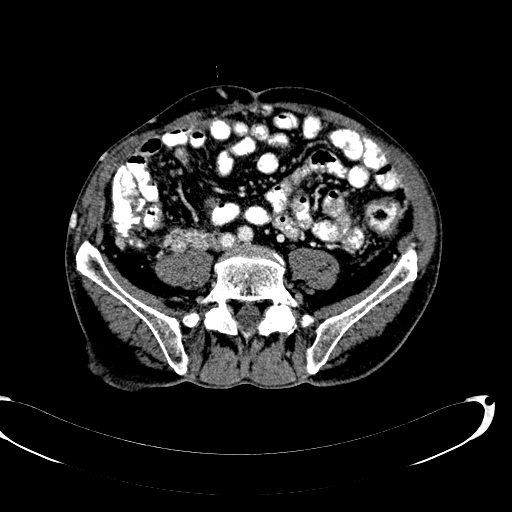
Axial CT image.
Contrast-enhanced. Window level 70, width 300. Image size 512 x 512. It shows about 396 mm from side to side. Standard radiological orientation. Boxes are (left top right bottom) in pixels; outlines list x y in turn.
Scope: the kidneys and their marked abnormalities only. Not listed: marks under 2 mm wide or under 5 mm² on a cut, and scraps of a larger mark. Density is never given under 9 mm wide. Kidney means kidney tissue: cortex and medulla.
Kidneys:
This slice is about 4 cm below the level of the kidney and shows no kidney.